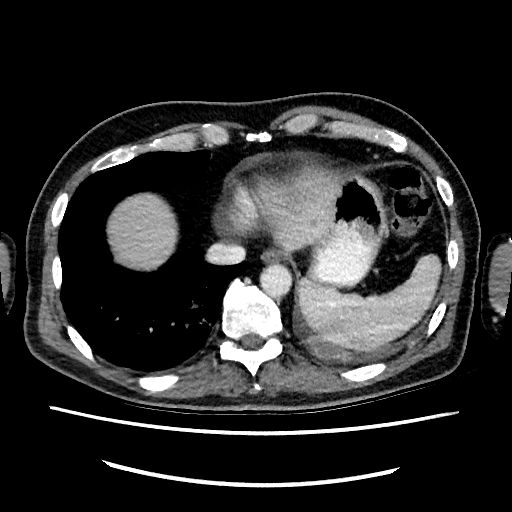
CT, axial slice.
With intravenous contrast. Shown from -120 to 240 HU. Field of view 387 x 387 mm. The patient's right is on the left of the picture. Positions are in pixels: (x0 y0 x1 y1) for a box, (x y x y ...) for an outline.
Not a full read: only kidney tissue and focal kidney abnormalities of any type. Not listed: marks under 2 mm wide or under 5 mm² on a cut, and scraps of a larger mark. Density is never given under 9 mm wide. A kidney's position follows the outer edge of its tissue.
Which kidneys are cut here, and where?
The slice lies above the level of the kidney, by about 5 cm; no kidney tissue is cut.
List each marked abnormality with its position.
None.